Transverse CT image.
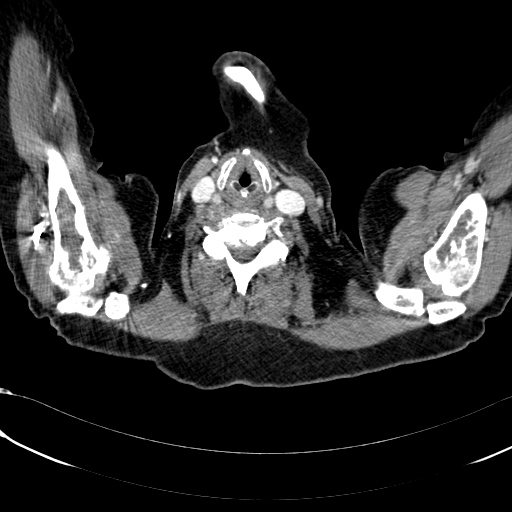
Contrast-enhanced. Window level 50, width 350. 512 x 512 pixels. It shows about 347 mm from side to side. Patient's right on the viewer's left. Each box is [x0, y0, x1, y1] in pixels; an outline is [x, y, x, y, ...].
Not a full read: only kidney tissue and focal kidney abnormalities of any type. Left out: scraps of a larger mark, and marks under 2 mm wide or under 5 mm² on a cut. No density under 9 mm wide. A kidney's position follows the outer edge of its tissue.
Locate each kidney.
No kidney is on this slice, which lies about 25 cm above the level of the kidneys.
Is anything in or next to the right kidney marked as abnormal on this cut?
No.
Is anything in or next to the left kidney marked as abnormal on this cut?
No.